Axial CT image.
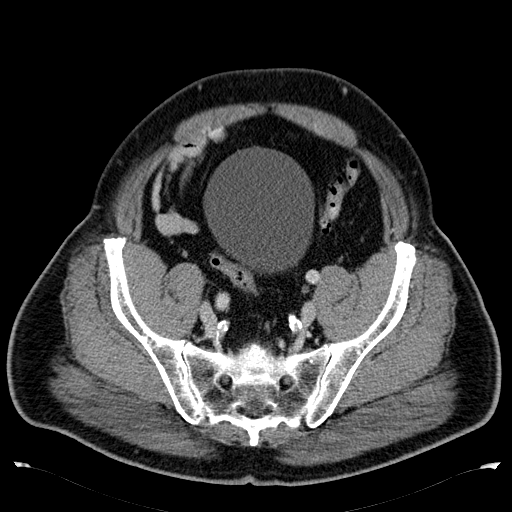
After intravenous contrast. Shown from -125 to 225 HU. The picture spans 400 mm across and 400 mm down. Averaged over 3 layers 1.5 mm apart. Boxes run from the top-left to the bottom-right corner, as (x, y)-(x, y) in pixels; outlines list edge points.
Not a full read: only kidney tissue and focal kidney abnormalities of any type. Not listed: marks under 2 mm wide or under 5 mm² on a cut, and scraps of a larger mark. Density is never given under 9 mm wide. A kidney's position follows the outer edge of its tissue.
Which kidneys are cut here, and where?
The slice lies below the level of the kidneys, by about 10 cm; no kidney tissue is cut.
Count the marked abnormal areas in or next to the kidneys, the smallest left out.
None.